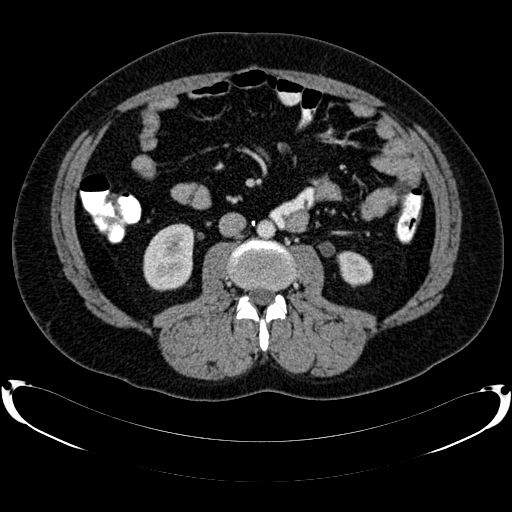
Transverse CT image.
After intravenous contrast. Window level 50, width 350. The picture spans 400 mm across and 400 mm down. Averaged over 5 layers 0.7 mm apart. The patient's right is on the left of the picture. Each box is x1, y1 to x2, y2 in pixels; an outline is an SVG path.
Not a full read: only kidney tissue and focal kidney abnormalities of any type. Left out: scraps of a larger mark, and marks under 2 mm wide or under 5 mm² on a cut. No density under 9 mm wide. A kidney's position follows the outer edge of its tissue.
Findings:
Right kidney tissue: outline M175 224L187 225L192 229L193 232L191 274L189 275L187 282L181 285L179 288L165 289L164 291H160L159 289L152 287L147 282L145 270L143 269V264L145 263V253L148 244L157 233L167 228L168 226Z; the slice crosses its lower pole. Left kidney tissue: outline M346 251L355 252L358 255L364 257L369 262L372 268V279L369 283L361 285H352L347 283L343 279L342 274L340 273L338 256L340 253Z; the slice crosses its lower pole.
No abnormality is recorded in either kidney on this cut.